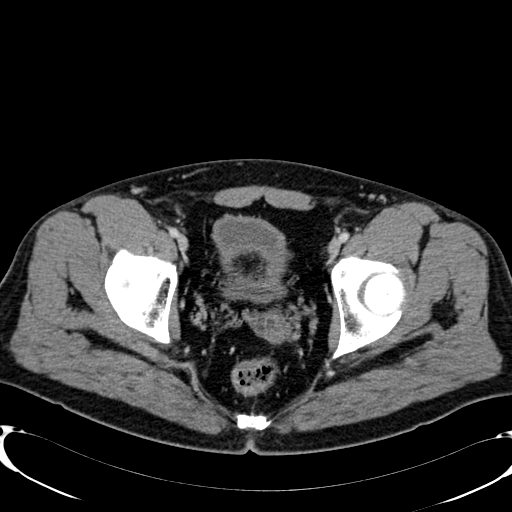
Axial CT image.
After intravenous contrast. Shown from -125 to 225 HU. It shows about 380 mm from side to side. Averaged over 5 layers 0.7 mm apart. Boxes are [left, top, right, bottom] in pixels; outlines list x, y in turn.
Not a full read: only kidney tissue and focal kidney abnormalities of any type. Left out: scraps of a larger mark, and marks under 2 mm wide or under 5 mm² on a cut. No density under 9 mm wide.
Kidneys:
This slice is about 20 cm below the level of the kidneys and shows no kidney.